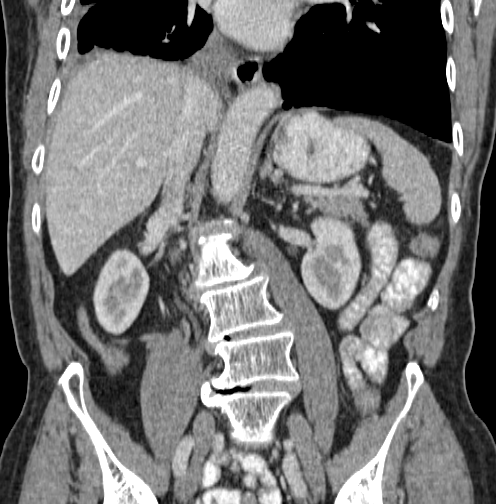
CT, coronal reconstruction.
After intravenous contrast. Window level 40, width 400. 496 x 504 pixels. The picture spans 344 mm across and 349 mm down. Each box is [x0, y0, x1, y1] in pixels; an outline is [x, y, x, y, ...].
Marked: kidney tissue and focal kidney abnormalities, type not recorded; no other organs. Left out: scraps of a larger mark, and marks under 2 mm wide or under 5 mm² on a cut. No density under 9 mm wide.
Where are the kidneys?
The right renal parenchyma is at [91, 247, 151, 335]. Left kidney [299, 217, 363, 311].
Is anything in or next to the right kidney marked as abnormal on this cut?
No. The right kidney shows no marked lesion here.
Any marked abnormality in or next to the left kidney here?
No. No focal abnormality is marked in the left kidney on this image.